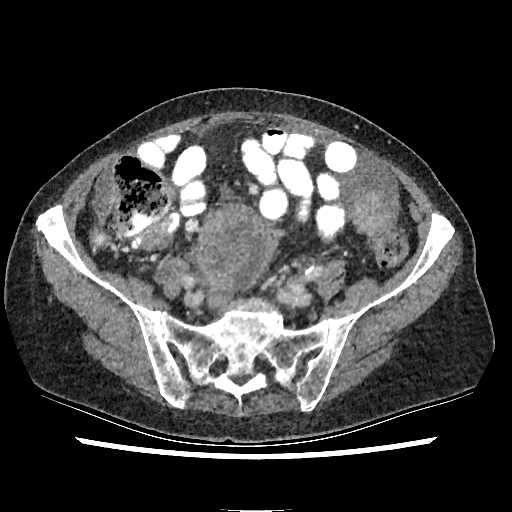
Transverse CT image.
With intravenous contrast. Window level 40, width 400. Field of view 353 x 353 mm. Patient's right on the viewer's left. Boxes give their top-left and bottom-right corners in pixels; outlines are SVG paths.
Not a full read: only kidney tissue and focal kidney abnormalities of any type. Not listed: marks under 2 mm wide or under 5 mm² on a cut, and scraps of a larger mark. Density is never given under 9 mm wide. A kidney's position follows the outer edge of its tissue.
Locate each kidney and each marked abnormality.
The slice lies below the level of the kidneys, by about 6 cm; no kidney tissue is cut.